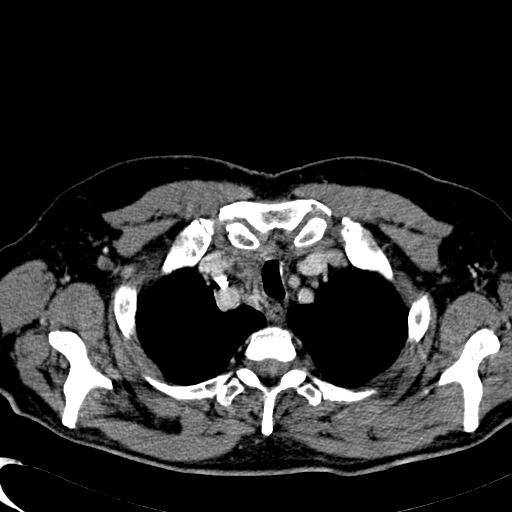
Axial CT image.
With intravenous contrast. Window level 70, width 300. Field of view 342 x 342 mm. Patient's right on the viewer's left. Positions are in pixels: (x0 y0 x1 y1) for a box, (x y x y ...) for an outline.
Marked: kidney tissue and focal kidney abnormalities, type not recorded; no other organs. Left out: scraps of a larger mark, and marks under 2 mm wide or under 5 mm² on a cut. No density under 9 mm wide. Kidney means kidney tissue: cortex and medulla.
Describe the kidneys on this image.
This slice is roughly 25 cm above the level of the kidneys and shows no kidney.